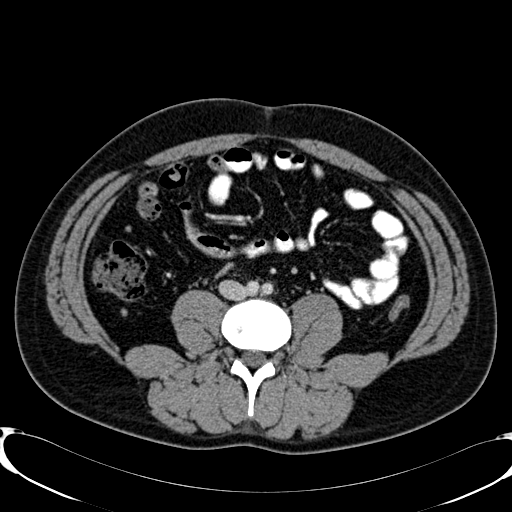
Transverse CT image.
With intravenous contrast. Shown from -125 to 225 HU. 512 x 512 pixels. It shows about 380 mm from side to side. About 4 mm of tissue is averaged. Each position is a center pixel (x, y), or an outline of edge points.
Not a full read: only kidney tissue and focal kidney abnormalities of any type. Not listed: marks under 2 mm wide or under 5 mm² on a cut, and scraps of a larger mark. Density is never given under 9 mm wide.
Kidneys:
This slice is roughly 4 cm below the level of the kidneys and shows no kidney.